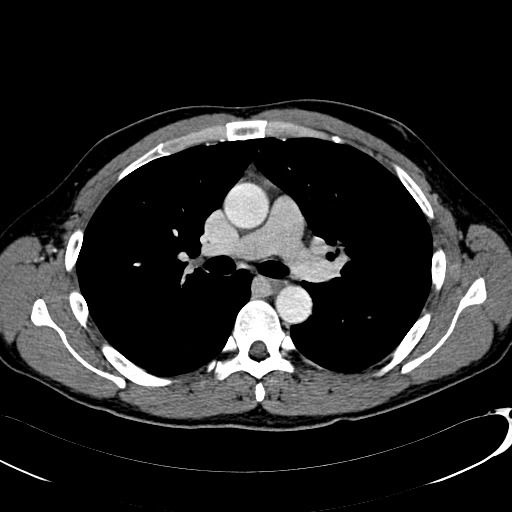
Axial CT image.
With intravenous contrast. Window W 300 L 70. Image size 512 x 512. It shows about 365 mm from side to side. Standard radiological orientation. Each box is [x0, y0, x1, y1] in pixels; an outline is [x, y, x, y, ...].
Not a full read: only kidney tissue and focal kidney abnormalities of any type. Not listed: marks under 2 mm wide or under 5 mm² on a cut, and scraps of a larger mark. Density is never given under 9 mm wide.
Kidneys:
The slice lies above the level of the kidneys, by about 17 cm; no kidney tissue is cut.